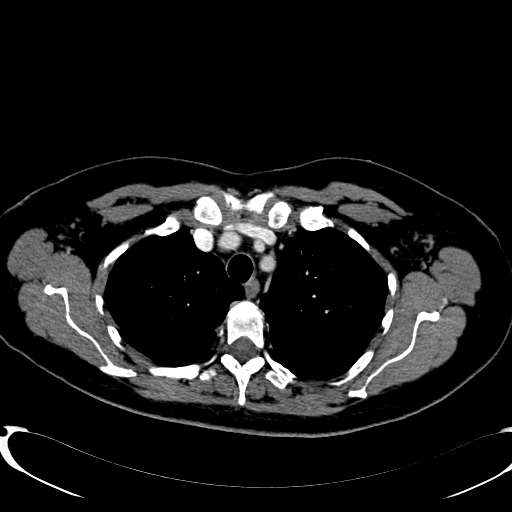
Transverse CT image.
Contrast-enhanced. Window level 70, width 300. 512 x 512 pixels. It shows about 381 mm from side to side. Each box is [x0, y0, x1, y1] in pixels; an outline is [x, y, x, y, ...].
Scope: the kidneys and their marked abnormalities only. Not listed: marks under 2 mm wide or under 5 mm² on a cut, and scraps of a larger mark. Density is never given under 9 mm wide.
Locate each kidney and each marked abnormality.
No kidney is on this slice, which lies about 21 cm above the level of the kidneys.